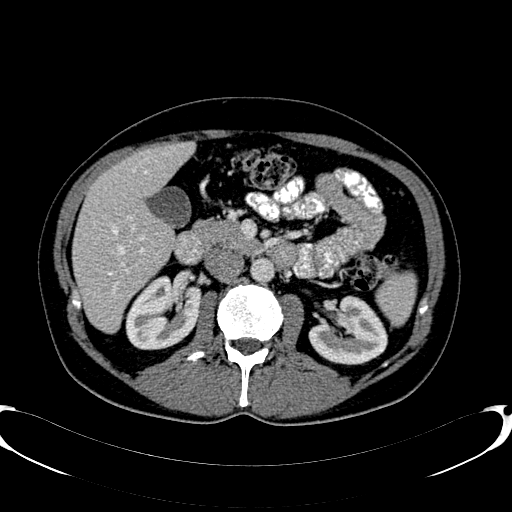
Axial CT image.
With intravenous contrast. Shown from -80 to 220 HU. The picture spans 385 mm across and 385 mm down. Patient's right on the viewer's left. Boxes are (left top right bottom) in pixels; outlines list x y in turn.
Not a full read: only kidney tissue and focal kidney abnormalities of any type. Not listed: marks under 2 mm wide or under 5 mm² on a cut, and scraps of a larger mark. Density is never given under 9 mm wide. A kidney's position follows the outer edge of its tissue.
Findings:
The right renal parenchyma is at (124 274 202 352), at the level of its interpolar region. Left kidney (307 294 389 366), cut through its interpolar region.
No focal abnormality is marked in either kidney on this image.